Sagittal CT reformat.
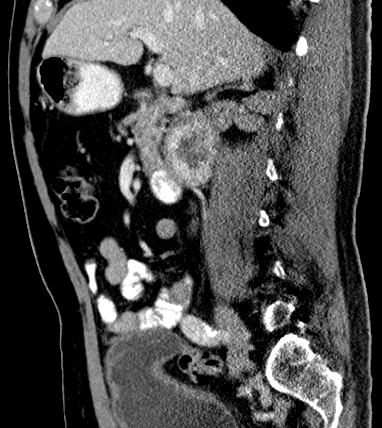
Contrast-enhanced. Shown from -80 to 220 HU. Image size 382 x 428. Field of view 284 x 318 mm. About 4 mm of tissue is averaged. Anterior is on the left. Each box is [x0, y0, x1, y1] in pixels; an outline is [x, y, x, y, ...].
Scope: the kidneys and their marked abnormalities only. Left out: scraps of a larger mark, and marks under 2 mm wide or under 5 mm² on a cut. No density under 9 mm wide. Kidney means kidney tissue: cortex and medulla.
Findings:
Right kidney tissue: outline [192, 114, 197, 114, 204, 117, 213, 126, 218, 151, 218, 159, 213, 176, 203, 185, 198, 187, 189, 187, 186, 185, 171, 161, 167, 147, 167, 143, 173, 130, 178, 126, 188, 124, 190, 122, 188, 117]; the outlined structure lies near the midline and may not be kidney.
The right kidney shows no marked abnormality here.